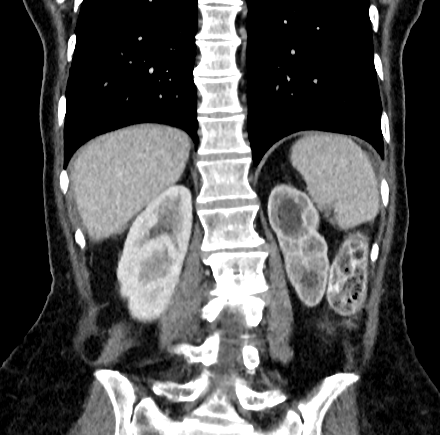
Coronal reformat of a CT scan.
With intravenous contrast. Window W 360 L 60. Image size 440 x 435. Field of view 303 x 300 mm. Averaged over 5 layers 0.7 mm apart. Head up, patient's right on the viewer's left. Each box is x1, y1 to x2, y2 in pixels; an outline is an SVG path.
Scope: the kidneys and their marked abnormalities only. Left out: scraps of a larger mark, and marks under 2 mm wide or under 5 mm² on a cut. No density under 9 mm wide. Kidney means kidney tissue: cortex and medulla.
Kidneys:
The right renal parenchyma is at x1=116 y1=183 x2=195 y2=319. The left renal parenchyma is at x1=266 y1=183 x2=331 y2=309.
No abnormality is recorded in either kidney on this cut.